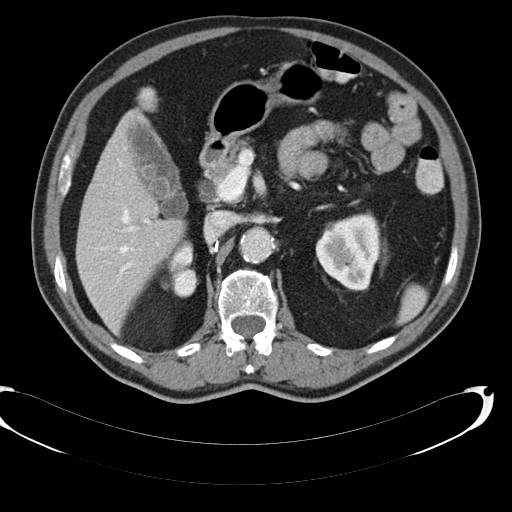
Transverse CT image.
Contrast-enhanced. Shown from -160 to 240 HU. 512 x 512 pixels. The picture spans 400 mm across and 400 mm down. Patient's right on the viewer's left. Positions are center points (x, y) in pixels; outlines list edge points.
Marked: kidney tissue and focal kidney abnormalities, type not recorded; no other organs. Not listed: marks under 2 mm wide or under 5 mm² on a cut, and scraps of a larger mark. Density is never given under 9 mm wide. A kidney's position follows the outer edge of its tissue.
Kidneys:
No right kidney on this image. Left kidney tissue: outline (358, 215) (370, 215) (378, 225) (379, 230) (379, 257) (374, 265) (374, 268) (372, 269) (369, 287) (363, 289) (362, 291) (355, 291) (354, 289) (347, 288) (338, 280) (326, 273) (323, 266) (320, 264) (316, 252) (317, 242) (323, 236) (326, 229) (331, 230) (333, 228) (332, 223) (337, 223) (338, 221) (352, 218) (353, 216), at the level of its upper pole.
- 5 x 5 mm lesion of the left kidney, anteromedial part, at center (330, 226).